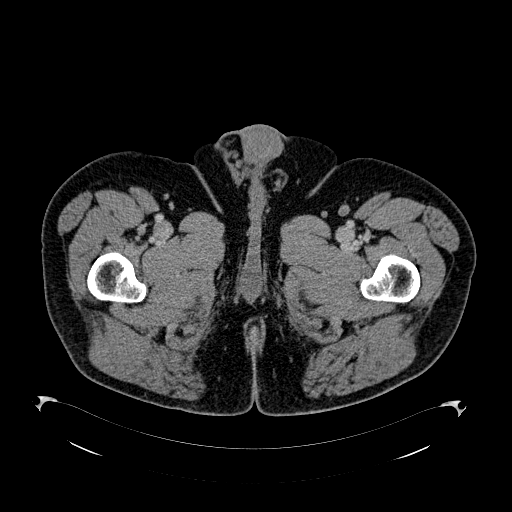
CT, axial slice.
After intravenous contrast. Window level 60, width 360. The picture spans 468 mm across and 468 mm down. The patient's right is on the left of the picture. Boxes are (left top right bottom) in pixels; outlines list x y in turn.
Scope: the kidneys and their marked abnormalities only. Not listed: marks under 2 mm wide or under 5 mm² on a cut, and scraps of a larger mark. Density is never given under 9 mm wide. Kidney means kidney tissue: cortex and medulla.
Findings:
This slice is about 29 cm below the level of the kidneys and shows no kidney.